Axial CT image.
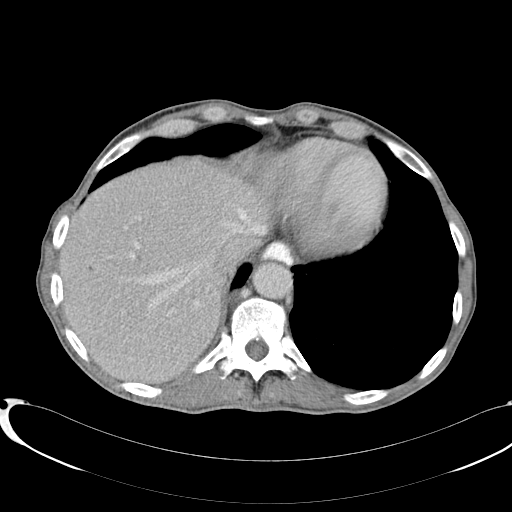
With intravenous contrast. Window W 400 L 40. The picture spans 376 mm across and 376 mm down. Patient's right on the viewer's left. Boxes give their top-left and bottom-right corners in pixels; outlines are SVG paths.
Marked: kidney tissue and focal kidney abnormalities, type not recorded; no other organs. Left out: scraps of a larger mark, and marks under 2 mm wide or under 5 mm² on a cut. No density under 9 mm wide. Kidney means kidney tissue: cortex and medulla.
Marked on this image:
No kidney is on this slice, which lies less than 3 cm above the level of the kidneys.